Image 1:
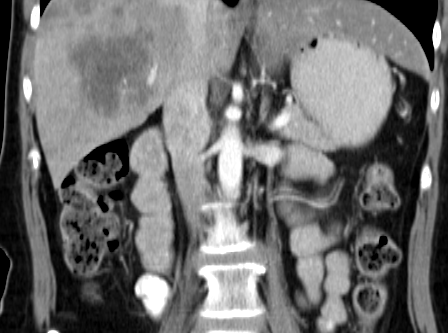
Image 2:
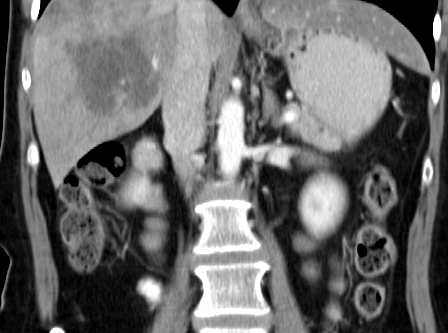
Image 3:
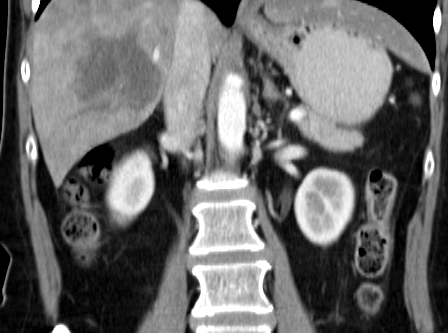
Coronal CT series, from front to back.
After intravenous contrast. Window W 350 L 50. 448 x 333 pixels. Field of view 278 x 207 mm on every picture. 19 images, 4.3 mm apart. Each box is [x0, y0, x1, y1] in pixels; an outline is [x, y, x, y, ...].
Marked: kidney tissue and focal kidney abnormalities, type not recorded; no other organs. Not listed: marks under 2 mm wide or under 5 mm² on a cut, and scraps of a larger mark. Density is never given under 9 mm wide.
Left kidney: first seen on image 2. The right kidney comes into view on image 2. Images 1 to 3: no focal abnormality recorded.
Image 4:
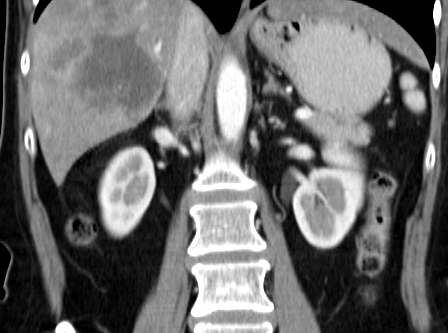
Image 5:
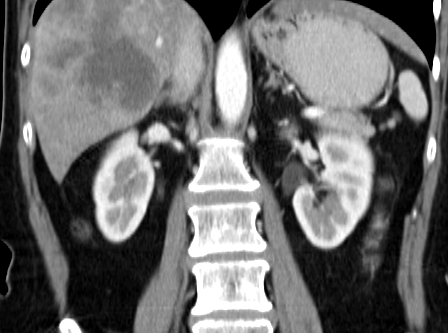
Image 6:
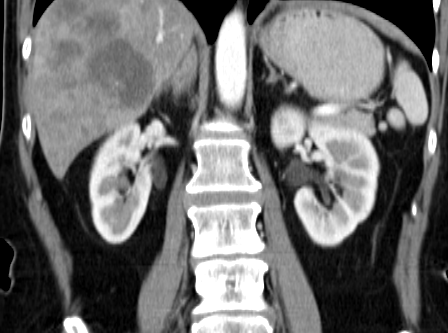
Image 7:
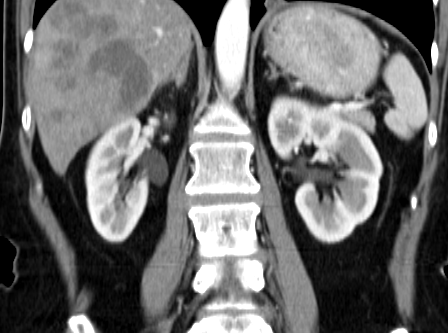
Image 6: right kidney [87, 121, 153, 246] and left kidney [270, 105, 381, 249]. Images 4 to 7: no focal abnormality recorded.
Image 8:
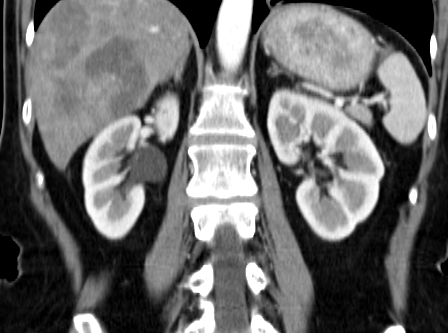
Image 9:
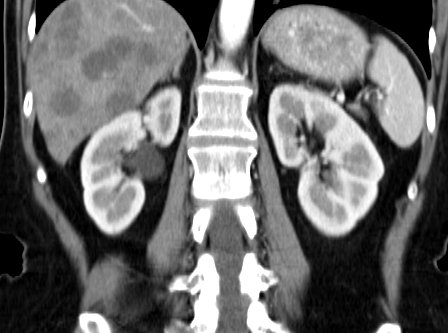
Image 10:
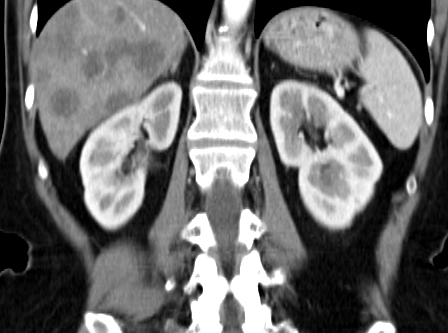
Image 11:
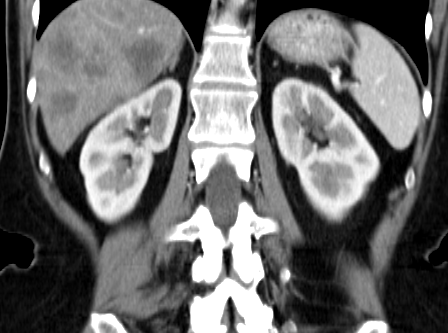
Image 11: right kidney [78, 77, 184, 222] and left kidney [270, 76, 381, 221]. The left kidney shows a focal abnormality that goes on past image 11.
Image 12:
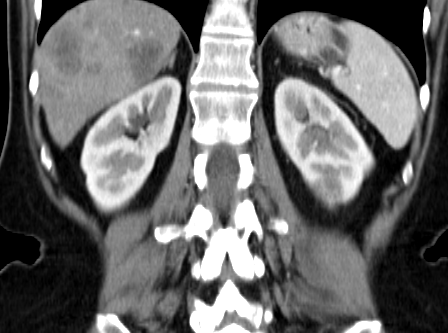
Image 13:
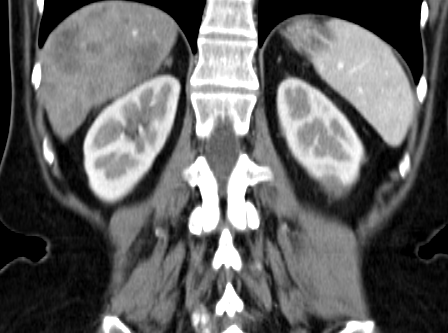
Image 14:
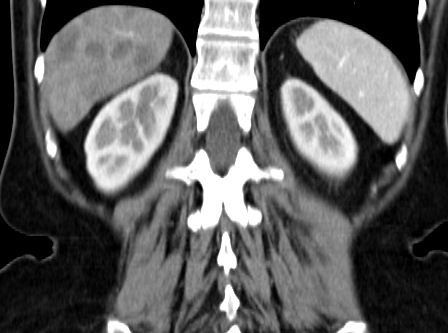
On image 13, right kidney [82, 73, 183, 202] and left kidney outline [288, 77, 298, 77, 307, 84, 315, 87, 344, 115, 344, 117, 360, 140, 363, 151, 363, 163, 358, 172, 358, 178, 346, 190, 343, 186, 344, 183, 334, 174, 323, 174, 319, 179, 313, 178, 293, 154, 287, 140, 282, 134, 281, 120, 278, 110, 278, 93, 281, 83]. Focal abnormality of the left kidney, posterior interpolar region, 19 x 15 mm, on images 11 to 14, widest on image 12 at [313, 175, 343, 200]; average density 80 HU, lower than the kidney tissue beside it (about 135 HU).
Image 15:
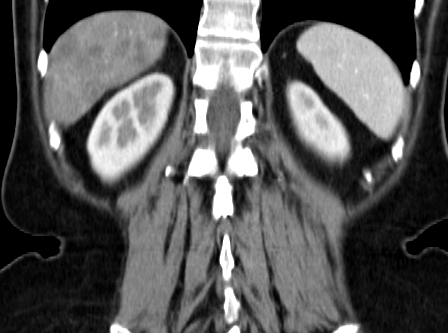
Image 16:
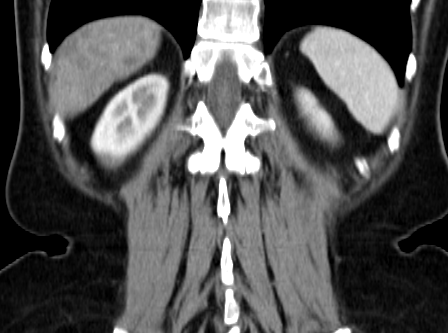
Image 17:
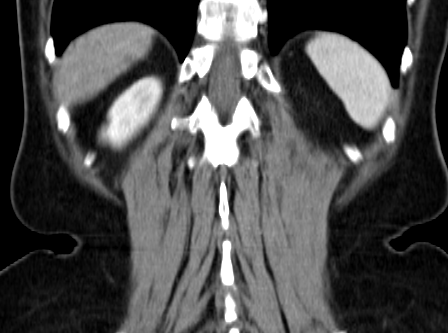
Image 16: right kidney [90, 73, 171, 164] and left kidney [296, 88, 337, 140]. The left kidney ends on image 16.
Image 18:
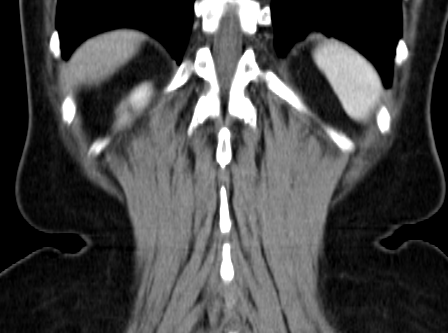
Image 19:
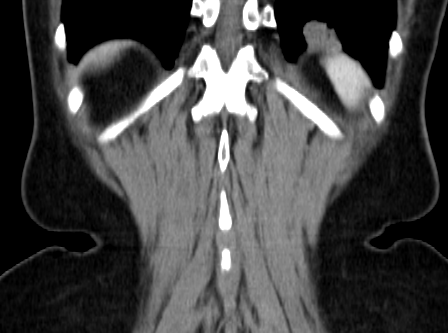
Image 18: right kidney [116, 82, 154, 125]. Images 18 to 19: no focal abnormality recorded. Right kidney: last seen on image 18.
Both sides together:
Right kidney: about 12 cm long, about 140 mL of kidney tissue, no marked focal abnormalities.
The left kidney measures about 11.5 cm from pole to pole (tissue volume about 150 mL), with one marked focal abnormality.